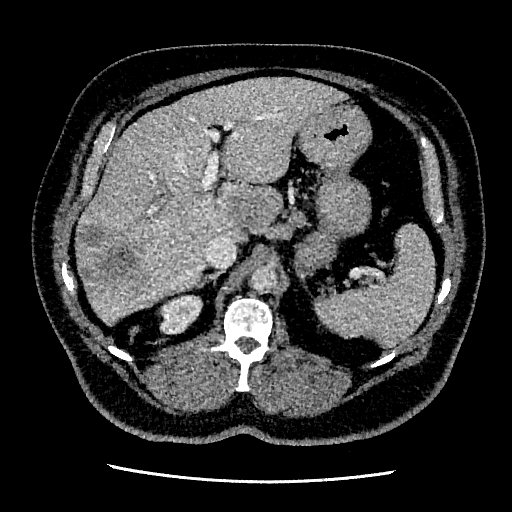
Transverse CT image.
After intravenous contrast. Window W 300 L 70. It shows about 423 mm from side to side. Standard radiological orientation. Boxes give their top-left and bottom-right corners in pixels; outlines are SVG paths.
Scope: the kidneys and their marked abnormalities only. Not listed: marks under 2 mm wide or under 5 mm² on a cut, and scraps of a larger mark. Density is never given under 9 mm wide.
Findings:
Right kidney tissue: x1=158 y1=294 x2=204 y2=336, at the level of its upper pole. This cut lies at the very end of the left kidney.
No focal abnormality is marked in the right kidney on this image.